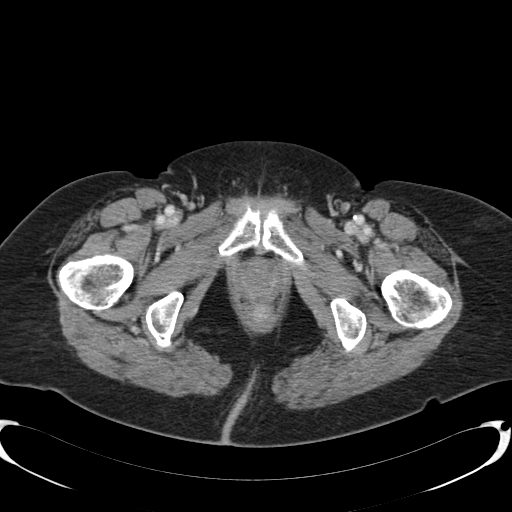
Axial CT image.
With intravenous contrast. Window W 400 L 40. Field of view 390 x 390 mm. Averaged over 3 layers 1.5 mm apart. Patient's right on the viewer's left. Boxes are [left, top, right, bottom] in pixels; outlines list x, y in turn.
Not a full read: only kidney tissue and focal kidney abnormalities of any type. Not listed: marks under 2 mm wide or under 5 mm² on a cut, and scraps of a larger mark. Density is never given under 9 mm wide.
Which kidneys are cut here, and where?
The slice lies below the level of the kidney, by roughly 20 cm; no kidney tissue is cut.
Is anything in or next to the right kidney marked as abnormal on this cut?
No.
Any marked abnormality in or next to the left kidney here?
No.